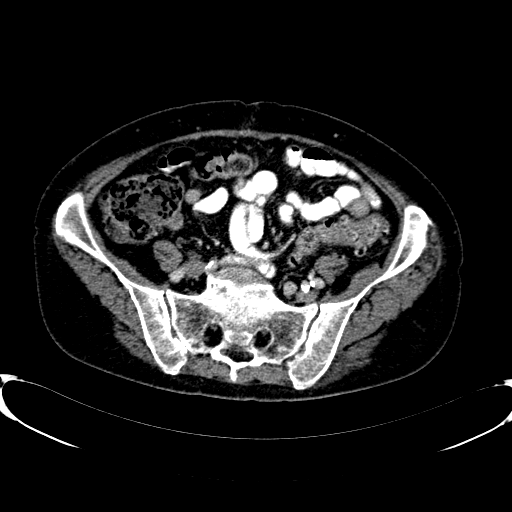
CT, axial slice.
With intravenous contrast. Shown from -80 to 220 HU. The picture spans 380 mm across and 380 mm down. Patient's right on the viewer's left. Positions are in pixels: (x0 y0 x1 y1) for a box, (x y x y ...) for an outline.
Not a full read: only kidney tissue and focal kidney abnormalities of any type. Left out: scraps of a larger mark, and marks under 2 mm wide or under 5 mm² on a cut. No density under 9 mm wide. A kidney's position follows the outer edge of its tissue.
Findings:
The slice lies below the level of the kidney, by roughly 3 cm; no kidney tissue is cut.